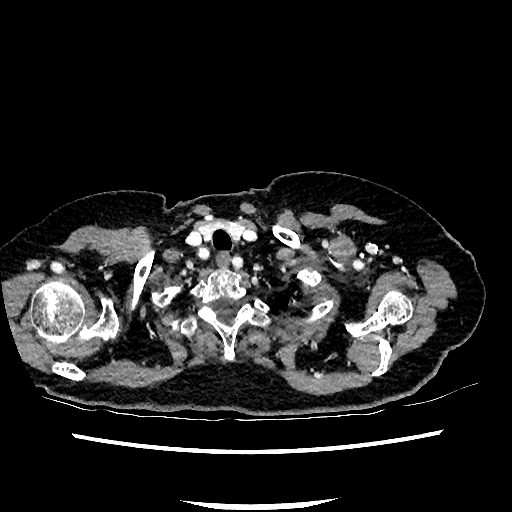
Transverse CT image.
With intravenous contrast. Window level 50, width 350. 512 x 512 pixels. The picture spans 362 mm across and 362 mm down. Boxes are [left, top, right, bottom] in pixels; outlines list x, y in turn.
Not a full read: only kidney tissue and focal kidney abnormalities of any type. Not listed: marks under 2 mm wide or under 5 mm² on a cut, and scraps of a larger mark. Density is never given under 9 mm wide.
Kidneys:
No kidney is on this slice, which lies roughly 26 cm above the level of the kidneys.